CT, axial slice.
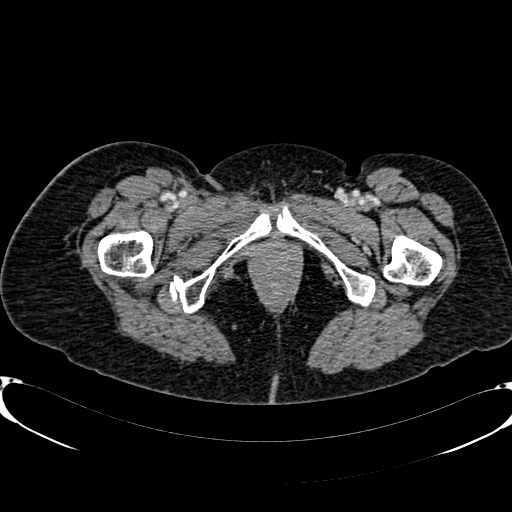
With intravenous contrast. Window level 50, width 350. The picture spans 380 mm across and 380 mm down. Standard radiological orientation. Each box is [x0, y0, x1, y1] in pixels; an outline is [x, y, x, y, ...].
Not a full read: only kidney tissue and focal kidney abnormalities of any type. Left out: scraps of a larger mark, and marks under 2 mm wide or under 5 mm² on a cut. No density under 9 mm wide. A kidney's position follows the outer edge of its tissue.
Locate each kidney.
The slice lies below the level of the kidneys, by about 20 cm; no kidney tissue is cut.
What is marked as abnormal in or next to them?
None.